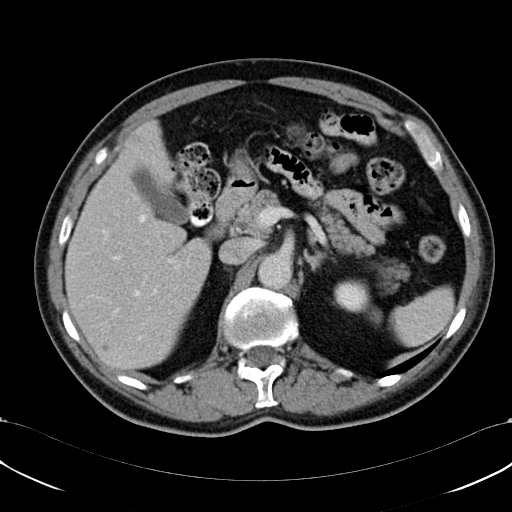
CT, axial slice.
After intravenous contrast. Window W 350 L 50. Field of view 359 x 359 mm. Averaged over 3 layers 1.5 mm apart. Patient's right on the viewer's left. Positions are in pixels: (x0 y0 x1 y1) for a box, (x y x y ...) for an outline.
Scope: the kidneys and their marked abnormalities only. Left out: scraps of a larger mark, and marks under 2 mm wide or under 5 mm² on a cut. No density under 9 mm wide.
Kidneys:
No right kidney on this image. Left kidney tissue: (333 280 370 313), at the level of its upper pole.
No lesion is recorded in the left kidney on this cut.